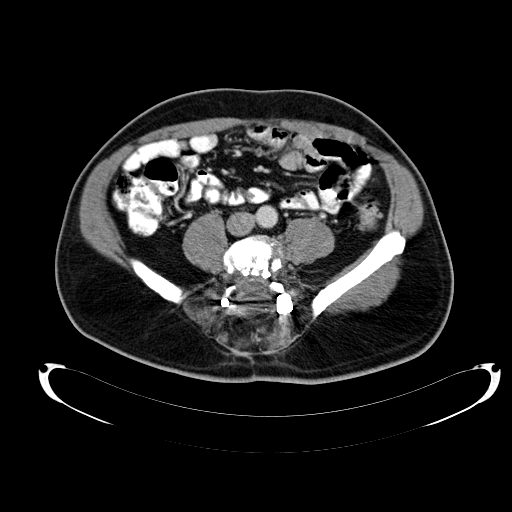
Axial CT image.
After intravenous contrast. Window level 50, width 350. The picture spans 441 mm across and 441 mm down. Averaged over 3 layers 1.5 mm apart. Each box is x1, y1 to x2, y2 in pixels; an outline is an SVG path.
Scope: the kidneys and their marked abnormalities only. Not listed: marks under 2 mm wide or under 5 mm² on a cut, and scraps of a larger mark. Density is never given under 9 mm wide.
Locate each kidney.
This slice is about 3 cm below the level of the kidneys and shows no kidney.
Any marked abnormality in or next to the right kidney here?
No.
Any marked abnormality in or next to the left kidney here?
No.